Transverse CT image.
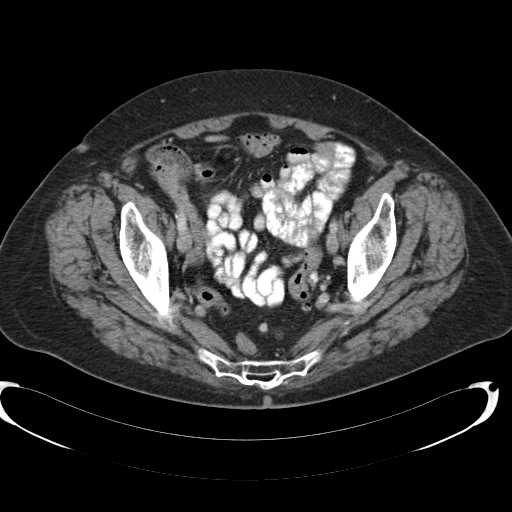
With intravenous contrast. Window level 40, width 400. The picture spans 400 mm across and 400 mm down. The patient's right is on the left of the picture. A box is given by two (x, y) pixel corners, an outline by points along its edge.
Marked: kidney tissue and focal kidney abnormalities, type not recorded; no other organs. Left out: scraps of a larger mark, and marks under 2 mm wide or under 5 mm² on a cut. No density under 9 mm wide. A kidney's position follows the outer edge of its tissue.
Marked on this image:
No kidney is on this slice, which lies roughly 9 cm below the level of the kidneys.